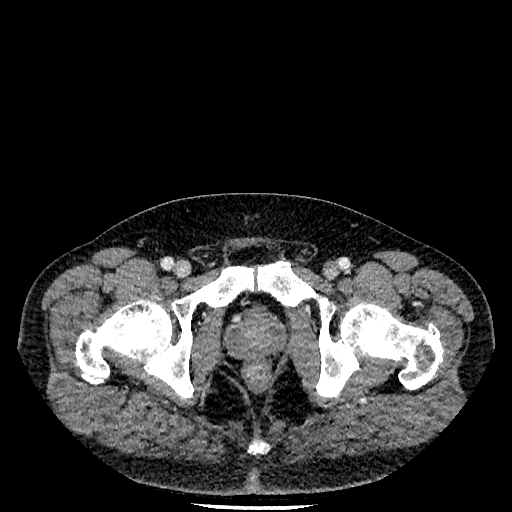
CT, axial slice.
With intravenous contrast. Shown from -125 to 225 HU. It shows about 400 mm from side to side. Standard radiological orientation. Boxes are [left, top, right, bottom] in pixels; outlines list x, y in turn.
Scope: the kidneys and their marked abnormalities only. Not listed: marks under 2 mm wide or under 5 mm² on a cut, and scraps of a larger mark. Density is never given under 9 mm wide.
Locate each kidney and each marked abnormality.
This slice is about 17 cm below the level of the kidney and shows no kidney.